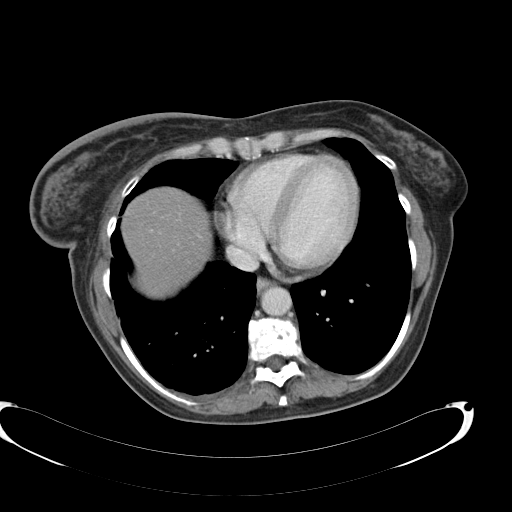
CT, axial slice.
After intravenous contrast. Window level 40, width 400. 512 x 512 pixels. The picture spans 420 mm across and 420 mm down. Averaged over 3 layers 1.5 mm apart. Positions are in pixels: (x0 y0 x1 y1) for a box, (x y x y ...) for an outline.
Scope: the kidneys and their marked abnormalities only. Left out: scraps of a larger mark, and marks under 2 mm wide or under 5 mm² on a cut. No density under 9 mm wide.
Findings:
This slice is roughly 7 cm above the level of the kidneys and shows no kidney.